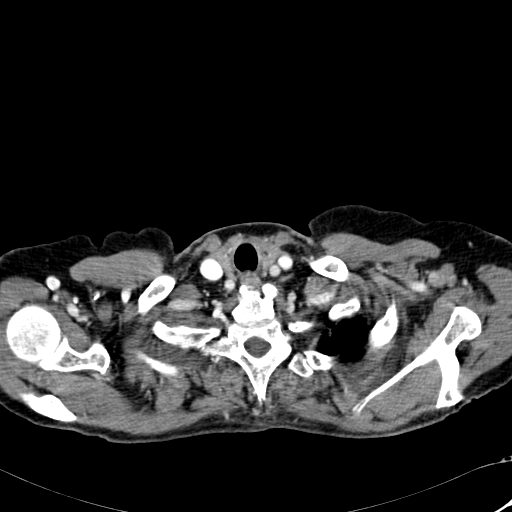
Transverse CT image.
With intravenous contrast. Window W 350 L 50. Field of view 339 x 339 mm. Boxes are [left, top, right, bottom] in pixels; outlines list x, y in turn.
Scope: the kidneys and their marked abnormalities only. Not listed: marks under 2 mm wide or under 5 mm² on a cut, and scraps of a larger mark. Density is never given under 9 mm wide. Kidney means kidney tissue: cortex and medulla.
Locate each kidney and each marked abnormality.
The slice lies above the level of the kidney, by about 27 cm; no kidney tissue is cut.